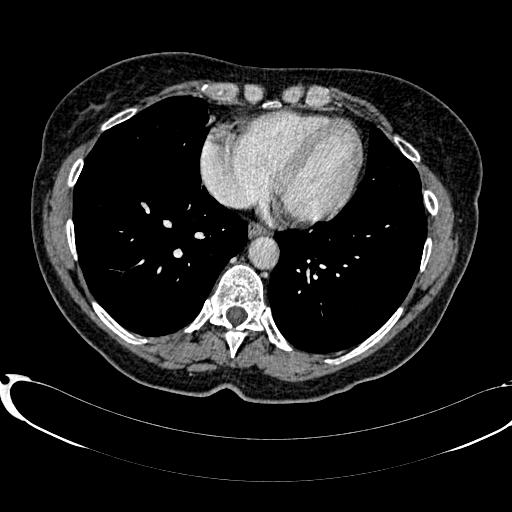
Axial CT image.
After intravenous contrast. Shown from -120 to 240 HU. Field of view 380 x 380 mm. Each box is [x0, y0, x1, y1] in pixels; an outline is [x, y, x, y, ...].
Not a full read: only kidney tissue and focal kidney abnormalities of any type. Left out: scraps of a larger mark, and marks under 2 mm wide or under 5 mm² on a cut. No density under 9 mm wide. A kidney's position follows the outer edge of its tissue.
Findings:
The slice lies above the level of the kidneys, by roughly 10 cm; no kidney tissue is cut.